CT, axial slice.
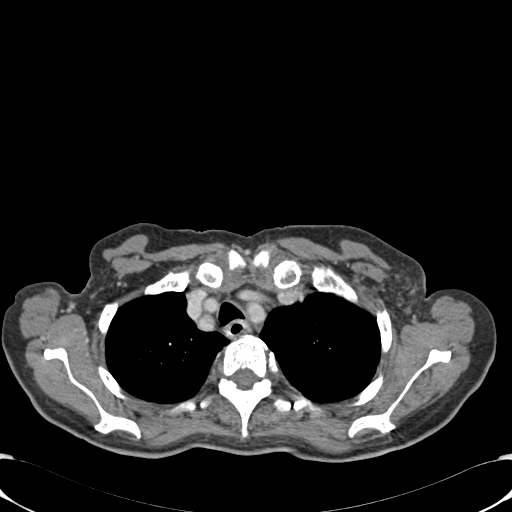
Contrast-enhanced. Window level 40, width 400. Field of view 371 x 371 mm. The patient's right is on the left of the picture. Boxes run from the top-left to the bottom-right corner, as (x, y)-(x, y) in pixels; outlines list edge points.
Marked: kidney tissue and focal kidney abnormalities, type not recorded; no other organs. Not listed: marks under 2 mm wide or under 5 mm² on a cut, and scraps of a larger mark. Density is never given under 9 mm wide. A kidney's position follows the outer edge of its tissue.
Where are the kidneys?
No kidney is on this slice, which lies roughly 25 cm above the level of the kidneys.
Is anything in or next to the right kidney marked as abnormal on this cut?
No.
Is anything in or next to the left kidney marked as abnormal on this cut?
No.